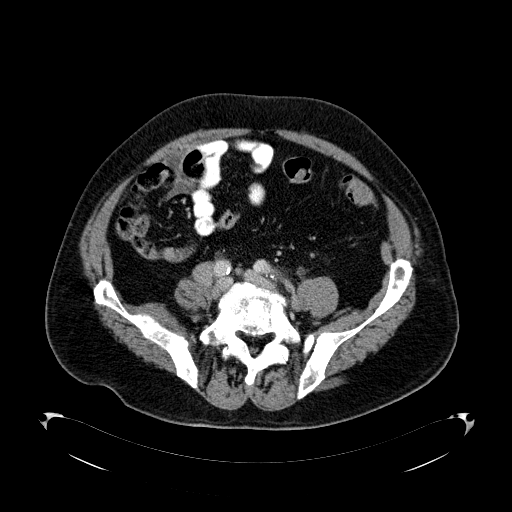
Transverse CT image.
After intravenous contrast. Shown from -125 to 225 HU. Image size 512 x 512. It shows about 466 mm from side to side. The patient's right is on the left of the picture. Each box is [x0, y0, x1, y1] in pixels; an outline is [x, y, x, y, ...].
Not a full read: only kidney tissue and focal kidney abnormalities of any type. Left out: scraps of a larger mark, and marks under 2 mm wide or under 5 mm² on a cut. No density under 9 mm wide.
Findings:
No kidney is on this slice, which lies roughly 8 cm below the level of the kidneys.